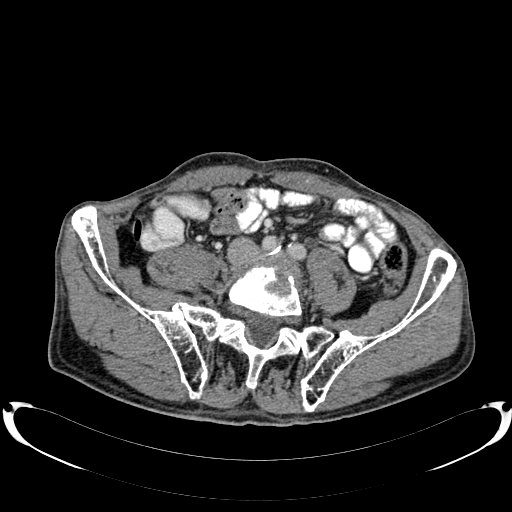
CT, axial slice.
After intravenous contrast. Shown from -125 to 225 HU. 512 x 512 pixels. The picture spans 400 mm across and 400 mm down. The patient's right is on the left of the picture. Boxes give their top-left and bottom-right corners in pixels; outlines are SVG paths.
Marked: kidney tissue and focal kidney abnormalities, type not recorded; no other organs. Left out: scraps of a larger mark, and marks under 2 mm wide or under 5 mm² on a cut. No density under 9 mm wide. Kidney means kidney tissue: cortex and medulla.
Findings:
The slice lies below the level of the kidneys, by roughly 4 cm; no kidney tissue is cut.